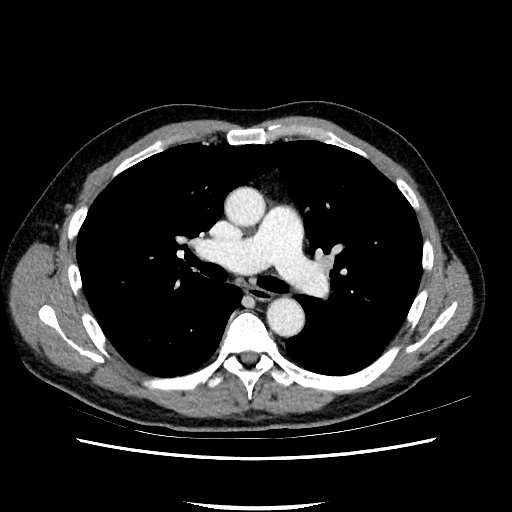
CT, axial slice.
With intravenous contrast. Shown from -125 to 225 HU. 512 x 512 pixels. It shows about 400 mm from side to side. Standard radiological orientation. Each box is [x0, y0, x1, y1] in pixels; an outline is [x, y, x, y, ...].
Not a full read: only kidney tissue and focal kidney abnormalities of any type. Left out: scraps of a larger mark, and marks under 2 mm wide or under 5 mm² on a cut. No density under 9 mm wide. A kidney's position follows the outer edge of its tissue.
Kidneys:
No kidney is on this slice, which lies roughly 15 cm above the level of the kidneys.